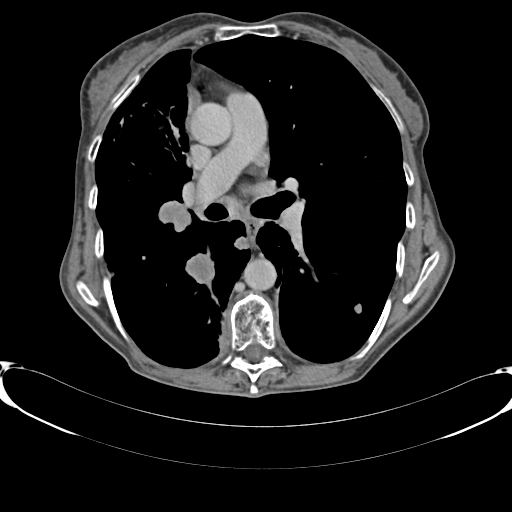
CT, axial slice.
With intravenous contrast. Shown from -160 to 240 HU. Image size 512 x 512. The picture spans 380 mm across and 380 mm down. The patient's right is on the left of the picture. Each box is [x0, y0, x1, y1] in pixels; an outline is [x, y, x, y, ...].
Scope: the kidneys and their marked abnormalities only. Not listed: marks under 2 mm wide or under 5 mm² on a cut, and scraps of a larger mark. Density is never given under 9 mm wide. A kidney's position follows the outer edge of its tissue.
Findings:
This slice is about 9 cm above the level of the kidneys and shows no kidney.